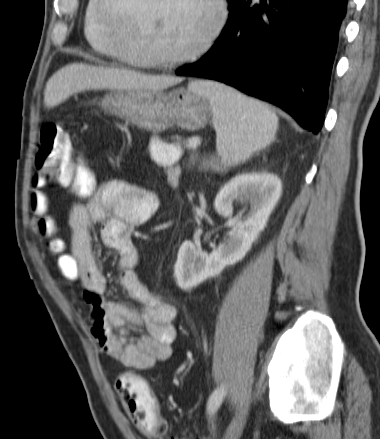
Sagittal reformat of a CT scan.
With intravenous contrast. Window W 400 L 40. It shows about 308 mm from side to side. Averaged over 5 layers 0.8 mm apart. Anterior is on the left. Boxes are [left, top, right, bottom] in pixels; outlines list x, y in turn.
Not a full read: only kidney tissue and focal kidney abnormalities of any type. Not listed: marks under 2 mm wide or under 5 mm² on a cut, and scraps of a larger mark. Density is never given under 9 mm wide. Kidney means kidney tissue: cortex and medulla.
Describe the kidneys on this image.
Left kidney tissue: outline [264, 170, 274, 174, 278, 174, 282, 182, 282, 192, 278, 203, 276, 204, 275, 208, 269, 217, 267, 224, 257, 240, 254, 242, 251, 249, 242, 260, 232, 266, 227, 267, 216, 277, 210, 278, 189, 292, 180, 289, 174, 279, 174, 265, 177, 260, 180, 245, 184, 241, 191, 240, 197, 246, 209, 253, 225, 240, 231, 228, 231, 226, 229, 223, 229, 219, 218, 214, 215, 209, 215, 198, 217, 193, 220, 191, 223, 185, 237, 174].
The left kidney shows no marked lesion here.